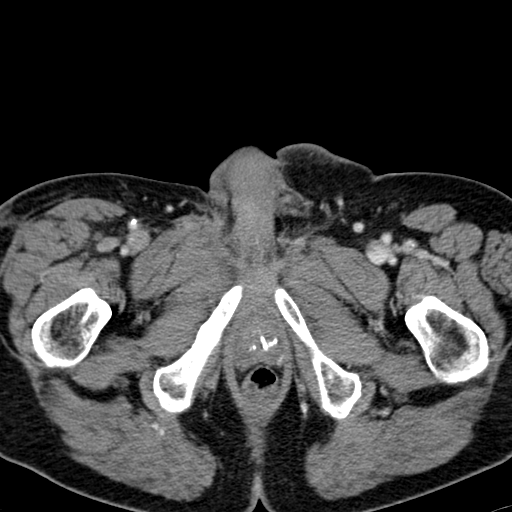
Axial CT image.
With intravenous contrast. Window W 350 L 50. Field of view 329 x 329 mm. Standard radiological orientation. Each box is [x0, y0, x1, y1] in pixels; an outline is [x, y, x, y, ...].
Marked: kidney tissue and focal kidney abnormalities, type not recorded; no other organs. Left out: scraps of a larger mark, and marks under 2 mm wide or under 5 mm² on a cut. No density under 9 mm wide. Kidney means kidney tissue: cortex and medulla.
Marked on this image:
No kidney is on this slice, which lies about 20 cm below the level of the kidneys.